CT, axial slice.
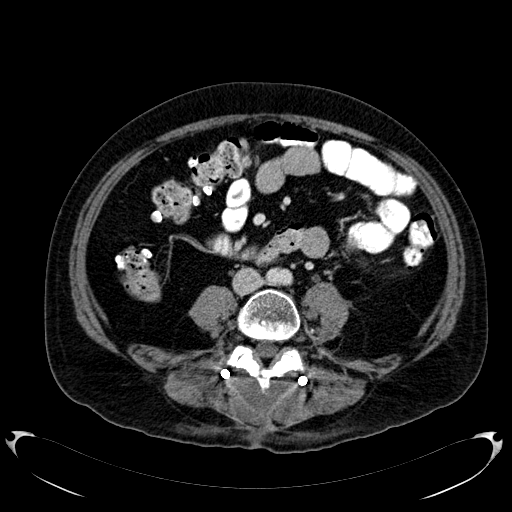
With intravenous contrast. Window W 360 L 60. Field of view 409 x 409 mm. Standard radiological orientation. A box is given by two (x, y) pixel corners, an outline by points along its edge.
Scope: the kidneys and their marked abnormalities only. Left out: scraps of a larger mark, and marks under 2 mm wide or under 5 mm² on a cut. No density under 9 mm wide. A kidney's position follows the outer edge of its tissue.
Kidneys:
This slice is less than 3 cm below the level of the kidneys and shows no kidney.